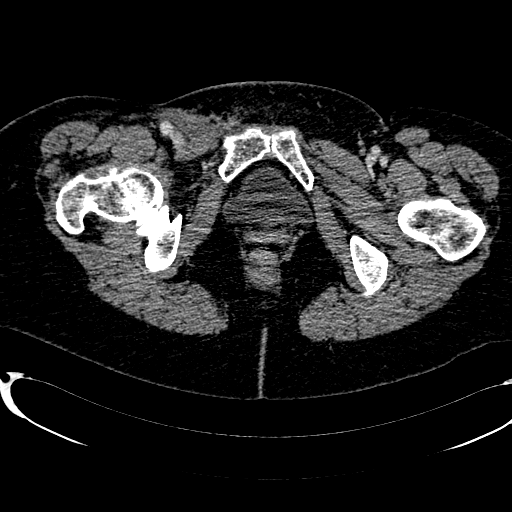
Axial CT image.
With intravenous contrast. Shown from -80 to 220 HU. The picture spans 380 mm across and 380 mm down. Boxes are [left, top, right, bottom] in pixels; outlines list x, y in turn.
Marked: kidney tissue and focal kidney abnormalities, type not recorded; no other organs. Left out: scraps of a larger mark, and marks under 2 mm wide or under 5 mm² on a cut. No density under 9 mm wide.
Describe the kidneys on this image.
The slice lies below the level of the kidneys, by about 16 cm; no kidney tissue is cut.